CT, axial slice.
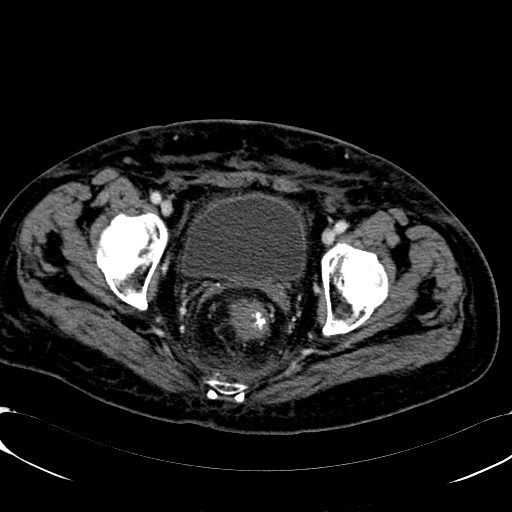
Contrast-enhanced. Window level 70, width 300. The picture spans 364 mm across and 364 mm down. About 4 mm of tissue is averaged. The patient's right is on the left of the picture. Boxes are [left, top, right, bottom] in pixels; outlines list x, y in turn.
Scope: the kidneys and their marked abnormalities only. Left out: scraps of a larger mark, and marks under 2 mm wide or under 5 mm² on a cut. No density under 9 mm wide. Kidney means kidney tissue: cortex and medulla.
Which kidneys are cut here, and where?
No kidney is on this slice, which lies roughly 13 cm below the level of the kidneys.
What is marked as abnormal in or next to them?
None.